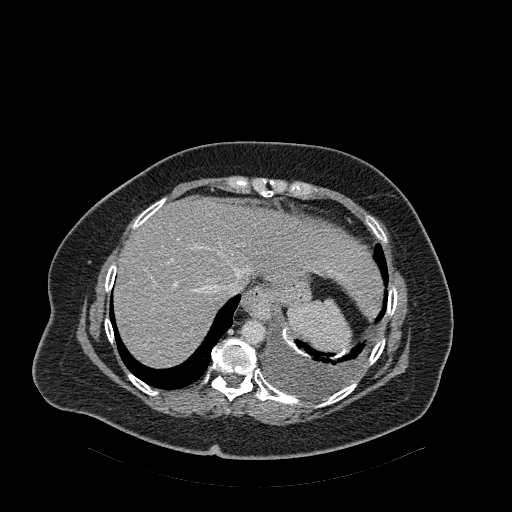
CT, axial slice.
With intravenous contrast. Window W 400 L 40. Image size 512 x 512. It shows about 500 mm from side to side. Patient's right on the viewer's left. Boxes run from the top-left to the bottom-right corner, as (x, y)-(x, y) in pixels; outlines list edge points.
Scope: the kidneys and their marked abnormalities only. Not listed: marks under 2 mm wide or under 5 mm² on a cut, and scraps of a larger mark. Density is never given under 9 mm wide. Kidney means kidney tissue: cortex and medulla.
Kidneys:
No kidney is on this slice, which lies roughly 6 cm above the level of the kidneys.